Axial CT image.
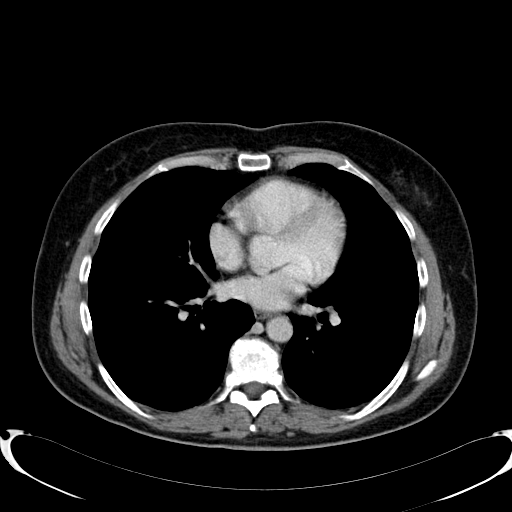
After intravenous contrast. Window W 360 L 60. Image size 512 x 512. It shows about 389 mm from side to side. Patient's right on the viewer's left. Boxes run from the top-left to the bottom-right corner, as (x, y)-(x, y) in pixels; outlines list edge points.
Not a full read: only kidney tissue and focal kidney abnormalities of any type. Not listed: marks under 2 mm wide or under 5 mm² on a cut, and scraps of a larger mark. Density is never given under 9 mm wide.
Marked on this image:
This slice is about 10 cm above the level of the kidneys and shows no kidney.